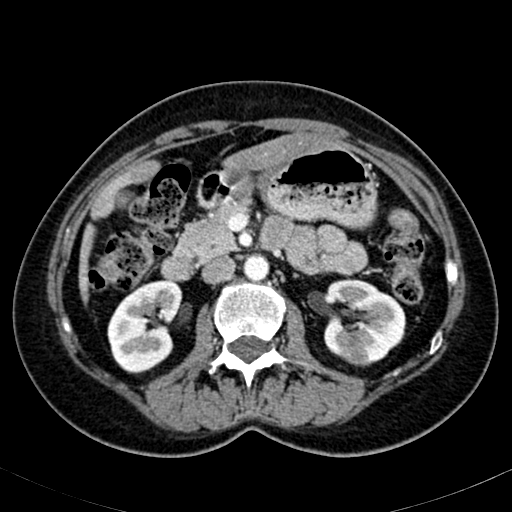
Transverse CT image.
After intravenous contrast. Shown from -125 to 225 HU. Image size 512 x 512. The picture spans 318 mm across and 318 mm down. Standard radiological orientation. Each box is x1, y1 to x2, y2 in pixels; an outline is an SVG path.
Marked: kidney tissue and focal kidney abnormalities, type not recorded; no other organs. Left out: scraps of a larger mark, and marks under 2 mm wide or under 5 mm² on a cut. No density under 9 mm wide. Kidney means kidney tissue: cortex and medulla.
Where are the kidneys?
The right renal parenchyma is at x1=106 y1=279 x2=184 y2=374. Left kidney tissue: outline M341 280H359L372 284L378 290L395 299L405 312L406 329L403 338L385 356L379 359L378 362H371L365 350L360 346L343 345L340 348V356L332 352L326 343L325 329L332 317L339 319L340 323L346 329H357L358 327L356 325L365 321L367 324L368 322L367 311L365 312L362 310H355L345 302L331 299L329 287L334 282Z, cut through its interpolar region.
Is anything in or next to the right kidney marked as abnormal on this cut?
No. No focal abnormality is marked in the right kidney on this image.
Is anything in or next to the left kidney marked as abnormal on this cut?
Yes. The left kidney has a lesion of 21 x 13 mm, posterior part, at x1=339 y1=344 x2=372 y2=366; mean about 75 HU, hypodense to the adjacent parenchyma (105 HU).